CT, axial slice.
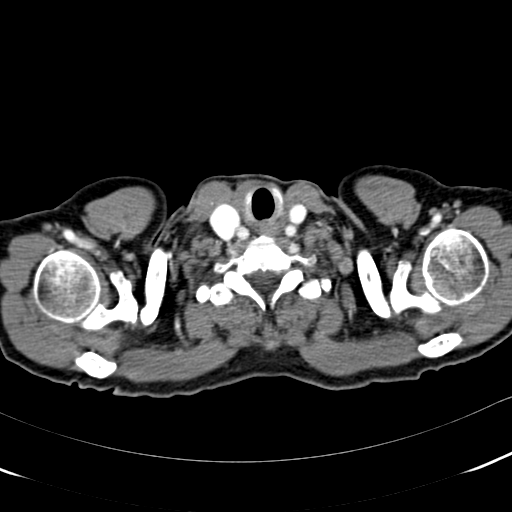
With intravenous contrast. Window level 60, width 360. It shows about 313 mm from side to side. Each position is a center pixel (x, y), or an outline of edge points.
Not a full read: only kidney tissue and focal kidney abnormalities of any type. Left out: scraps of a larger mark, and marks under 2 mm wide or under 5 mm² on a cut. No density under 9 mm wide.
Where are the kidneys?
This slice is roughly 24 cm above the level of the kidneys and shows no kidney.
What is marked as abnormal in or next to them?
None.